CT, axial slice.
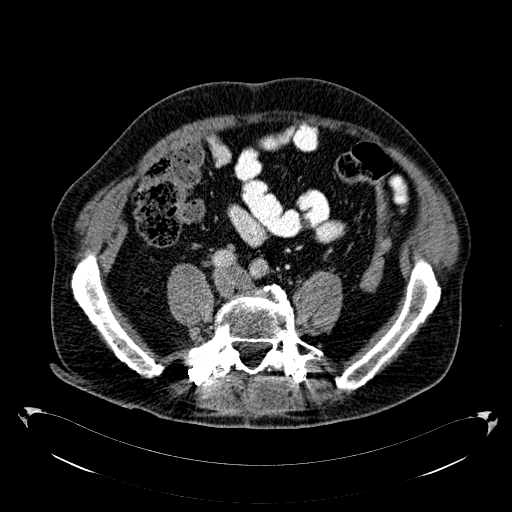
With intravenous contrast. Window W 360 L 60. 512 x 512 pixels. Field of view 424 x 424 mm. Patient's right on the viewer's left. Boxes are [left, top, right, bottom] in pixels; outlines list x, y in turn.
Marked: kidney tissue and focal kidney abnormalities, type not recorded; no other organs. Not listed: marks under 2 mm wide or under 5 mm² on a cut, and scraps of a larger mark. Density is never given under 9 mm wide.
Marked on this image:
This slice is roughly 4 cm below the level of the kidney and shows no kidney.